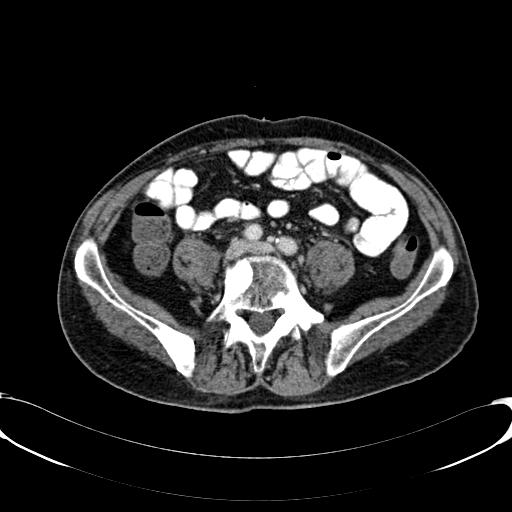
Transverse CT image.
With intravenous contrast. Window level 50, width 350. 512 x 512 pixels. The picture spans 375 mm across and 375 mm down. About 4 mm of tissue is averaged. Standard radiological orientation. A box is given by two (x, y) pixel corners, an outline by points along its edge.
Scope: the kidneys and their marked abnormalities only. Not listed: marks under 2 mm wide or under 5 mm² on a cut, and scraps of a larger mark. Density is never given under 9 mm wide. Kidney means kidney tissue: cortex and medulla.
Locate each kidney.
This slice is roughly 5 cm below the level of the kidneys and shows no kidney.
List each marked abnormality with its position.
None.